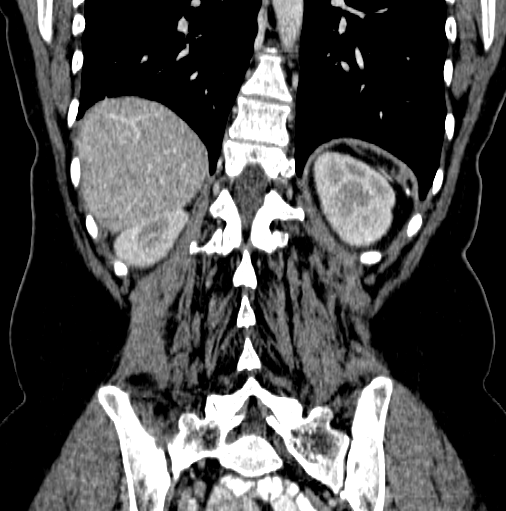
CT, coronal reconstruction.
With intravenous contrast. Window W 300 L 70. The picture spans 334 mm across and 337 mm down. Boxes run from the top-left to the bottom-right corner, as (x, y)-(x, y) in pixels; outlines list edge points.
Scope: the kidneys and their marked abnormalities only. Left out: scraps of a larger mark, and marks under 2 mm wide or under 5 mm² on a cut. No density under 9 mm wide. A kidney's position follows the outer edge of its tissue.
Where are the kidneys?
Right kidney (112, 207)-(191, 270). Left kidney (311, 150)-(397, 251).
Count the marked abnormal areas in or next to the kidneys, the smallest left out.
None.
No focal abnormality is marked in either kidney on this image.